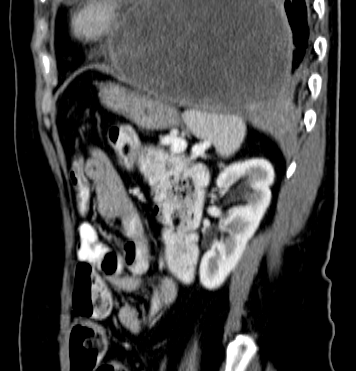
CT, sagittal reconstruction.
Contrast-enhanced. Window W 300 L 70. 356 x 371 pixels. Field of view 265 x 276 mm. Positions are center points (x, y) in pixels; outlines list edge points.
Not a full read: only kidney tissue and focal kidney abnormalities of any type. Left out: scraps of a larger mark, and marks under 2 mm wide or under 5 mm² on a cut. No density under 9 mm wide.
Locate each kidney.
Left kidney tissue: outline (247, 159) (266, 159) (272, 164) (275, 177) (273, 184) (270, 187) (270, 190) (272, 192) (272, 200) (269, 203) (269, 206) (254, 234) (246, 242) (243, 253) (232, 272) (225, 279) (223, 284) (216, 289) (210, 290) (206, 288) (200, 281) (201, 260) (215, 240) (224, 238) (228, 216) (232, 211) (233, 207) (242, 205) (244, 203) (244, 198) (251, 188) (244, 176) (240, 178) (228, 189) (222, 189) (218, 187) (217, 179) (220, 173) (229, 165) (234, 162).
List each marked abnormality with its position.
The left kidney shows no marked abnormality here.